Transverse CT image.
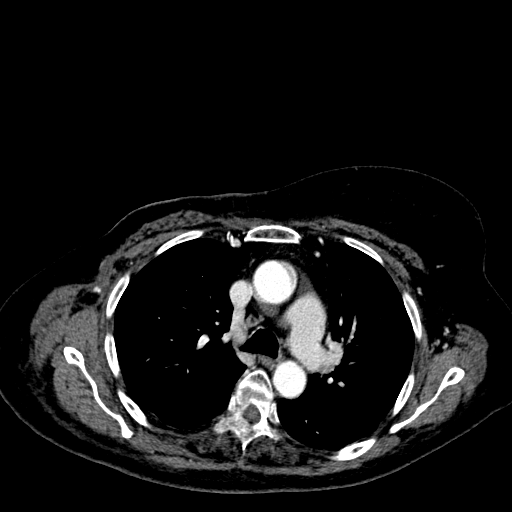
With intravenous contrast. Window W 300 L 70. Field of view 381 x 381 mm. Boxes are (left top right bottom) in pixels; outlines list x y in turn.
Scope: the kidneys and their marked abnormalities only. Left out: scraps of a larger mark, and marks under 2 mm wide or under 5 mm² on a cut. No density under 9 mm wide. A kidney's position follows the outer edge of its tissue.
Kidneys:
The slice lies above the level of the kidneys, by roughly 14 cm; no kidney tissue is cut.